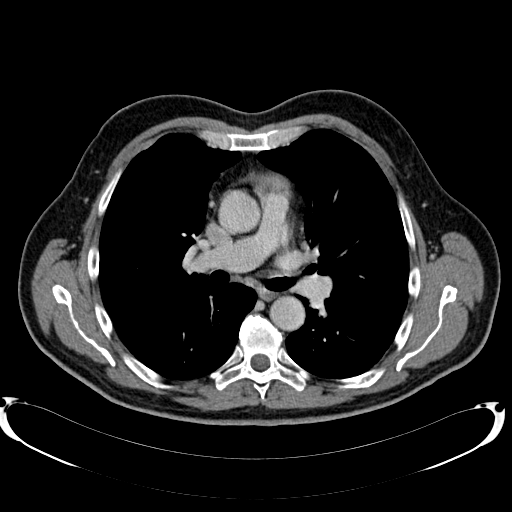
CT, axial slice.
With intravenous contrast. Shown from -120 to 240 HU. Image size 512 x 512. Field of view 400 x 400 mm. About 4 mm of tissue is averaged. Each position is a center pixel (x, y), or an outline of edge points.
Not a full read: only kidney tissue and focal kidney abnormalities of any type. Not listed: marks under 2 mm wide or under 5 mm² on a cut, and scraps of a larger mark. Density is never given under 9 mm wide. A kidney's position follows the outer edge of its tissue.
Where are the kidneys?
No kidney is on this slice, which lies roughly 13 cm above the level of the kidneys.
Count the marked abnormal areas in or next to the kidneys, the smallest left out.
None.